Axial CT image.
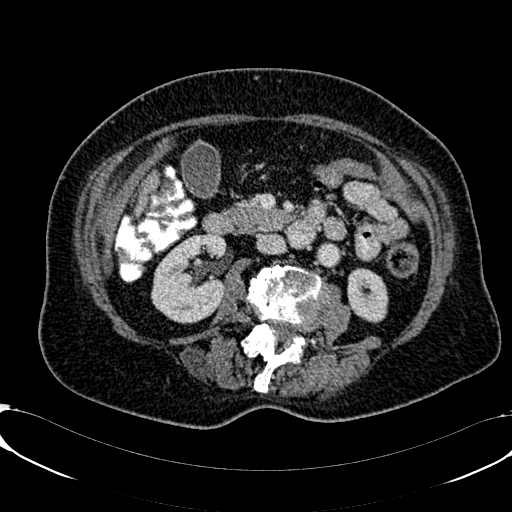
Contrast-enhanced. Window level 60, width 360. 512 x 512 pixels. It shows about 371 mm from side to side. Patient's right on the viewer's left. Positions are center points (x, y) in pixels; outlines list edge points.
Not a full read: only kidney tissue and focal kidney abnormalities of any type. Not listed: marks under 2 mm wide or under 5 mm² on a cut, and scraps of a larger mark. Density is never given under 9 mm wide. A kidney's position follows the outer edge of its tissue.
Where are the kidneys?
Right kidney tissue: outline (201, 235) (216, 235) (223, 238) (227, 242) (226, 254) (222, 258) (210, 258) (209, 254) (202, 250) (199, 255) (190, 260) (189, 267) (184, 271) (184, 272) (192, 276) (191, 285) (194, 287) (198, 287) (207, 281) (220, 280) (225, 286) (226, 293) (219, 307) (210, 316) (197, 322) (177, 322) (164, 315) (154, 305) (152, 300) (153, 275) (156, 267) (163, 257) (170, 251) (188, 238); the slice crosses its mid portion. Left kidney tissue: outline (358, 268) (364, 268) (376, 273) (382, 277) (385, 282) (388, 293) (388, 305) (385, 317) (379, 322) (369, 322) (364, 320) (353, 312) (349, 304) (347, 296) (348, 279) (350, 274) (355, 269); the slice crosses its lower pole.
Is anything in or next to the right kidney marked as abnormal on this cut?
No. No focal abnormality is marked in the right kidney on this image.
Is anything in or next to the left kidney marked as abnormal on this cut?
No. No focal lesion is recorded in the left kidney on this cut.